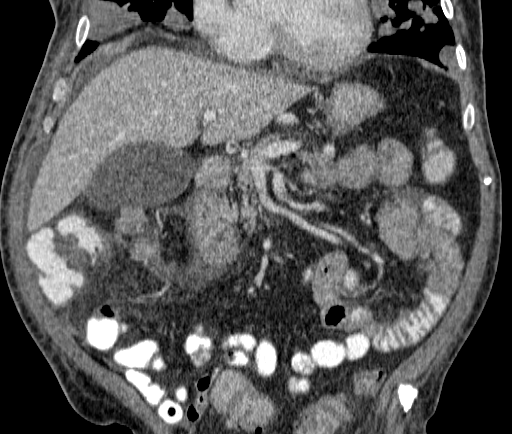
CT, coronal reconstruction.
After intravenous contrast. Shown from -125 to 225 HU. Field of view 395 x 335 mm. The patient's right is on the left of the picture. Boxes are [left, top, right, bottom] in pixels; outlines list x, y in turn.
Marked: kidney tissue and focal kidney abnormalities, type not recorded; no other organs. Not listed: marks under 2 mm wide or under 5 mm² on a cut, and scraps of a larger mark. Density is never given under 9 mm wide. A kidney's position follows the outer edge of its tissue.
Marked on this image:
On the right, this cut meets only the lesion; it joins the kidney tissue on other slices. The left kidney is not seen on this cut.
| Finding | Site and notes | Size | Density | Location |
|---|---|---|---|---|
| lesion, right kidney | - | 2.5 x 1.9 cm | attenuation near 50 HU | [115, 205, 150, 232] |
| lesion, right kidney | - | 2.4 x 1.7 cm | average density 60 HU | [128, 238, 161, 262] |